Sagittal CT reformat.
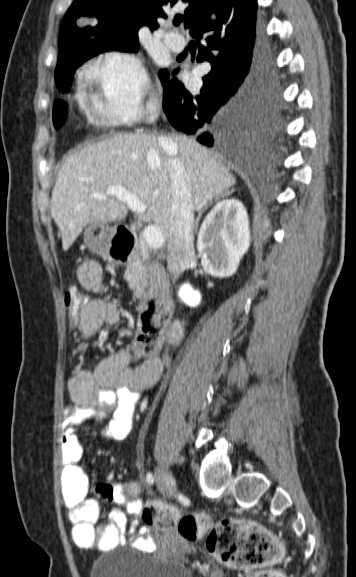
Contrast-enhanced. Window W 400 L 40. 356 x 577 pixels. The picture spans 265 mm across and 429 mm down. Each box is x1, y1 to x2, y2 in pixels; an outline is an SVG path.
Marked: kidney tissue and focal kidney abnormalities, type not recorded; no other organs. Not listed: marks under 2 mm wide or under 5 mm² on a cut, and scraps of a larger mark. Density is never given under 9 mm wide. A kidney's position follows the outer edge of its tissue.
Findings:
Right kidney tissue: outline M230 198L240 200L247 210V214L249 216V229L252 244L249 247V250L245 253L236 272L228 278H216L205 272L202 261L198 254V234L201 229L203 220L211 211L216 202L227 200Z.
No lesion is recorded in the right kidney on this cut.